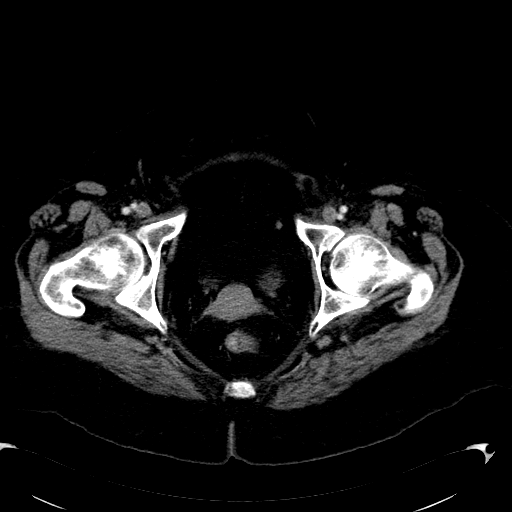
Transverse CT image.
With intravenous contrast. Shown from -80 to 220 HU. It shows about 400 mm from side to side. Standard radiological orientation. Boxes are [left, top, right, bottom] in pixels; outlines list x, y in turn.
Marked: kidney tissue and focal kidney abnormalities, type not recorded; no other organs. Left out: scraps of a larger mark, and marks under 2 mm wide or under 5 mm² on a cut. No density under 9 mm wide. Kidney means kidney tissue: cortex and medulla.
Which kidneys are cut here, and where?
The slice lies below the level of the kidneys, by about 18 cm; no kidney tissue is cut.
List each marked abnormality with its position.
None.